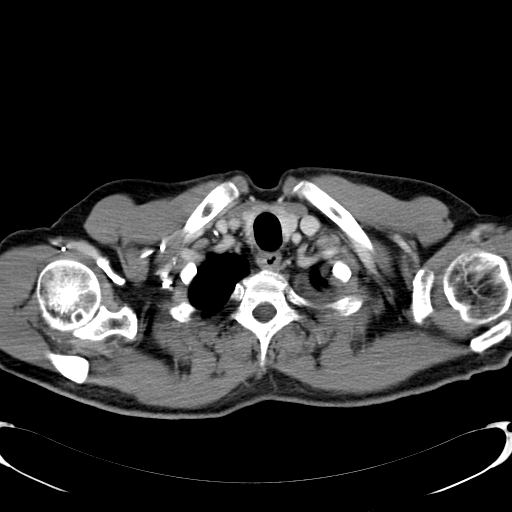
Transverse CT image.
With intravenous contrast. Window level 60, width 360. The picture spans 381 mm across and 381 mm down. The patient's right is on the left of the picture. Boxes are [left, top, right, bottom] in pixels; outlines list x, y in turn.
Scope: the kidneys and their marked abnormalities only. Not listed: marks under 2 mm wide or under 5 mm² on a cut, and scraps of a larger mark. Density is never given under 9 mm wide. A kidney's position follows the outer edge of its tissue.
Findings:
This slice is roughly 27 cm above the level of the kidneys and shows no kidney.